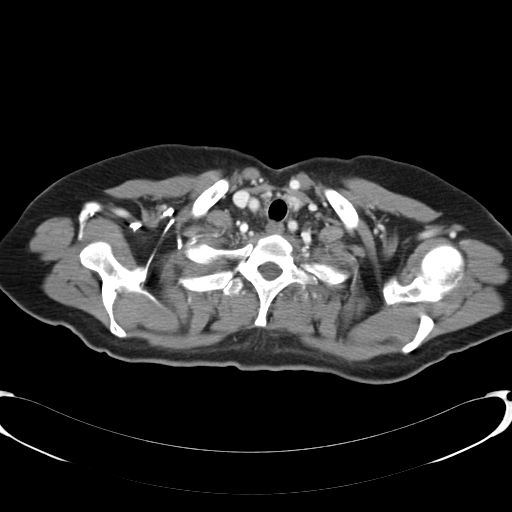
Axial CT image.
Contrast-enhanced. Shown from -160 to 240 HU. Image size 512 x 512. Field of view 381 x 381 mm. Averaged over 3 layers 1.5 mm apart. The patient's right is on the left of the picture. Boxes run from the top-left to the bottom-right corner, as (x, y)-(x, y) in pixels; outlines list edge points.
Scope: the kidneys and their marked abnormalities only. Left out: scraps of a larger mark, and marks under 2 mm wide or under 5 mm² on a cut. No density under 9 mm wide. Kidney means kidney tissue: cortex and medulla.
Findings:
This slice is about 20 cm above the level of the kidneys and shows no kidney.